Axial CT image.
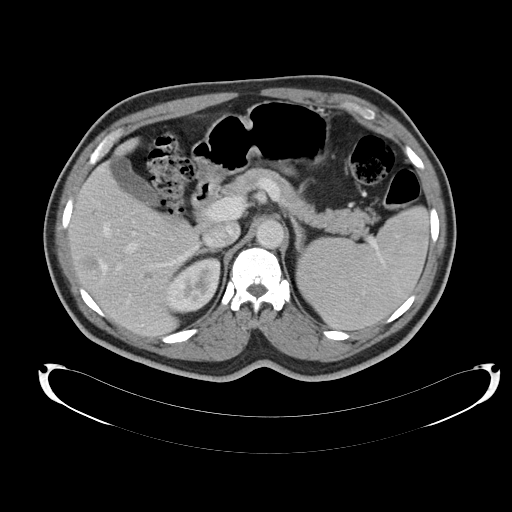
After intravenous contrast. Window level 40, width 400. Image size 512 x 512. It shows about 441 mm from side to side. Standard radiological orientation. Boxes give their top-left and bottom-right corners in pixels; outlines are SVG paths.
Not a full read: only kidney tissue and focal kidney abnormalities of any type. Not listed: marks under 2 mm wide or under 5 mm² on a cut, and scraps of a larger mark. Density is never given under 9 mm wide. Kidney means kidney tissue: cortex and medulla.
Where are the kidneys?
Right kidney x1=164 y1=257 x2=222 y2=314; the slice crosses its upper pole. No left kidney on this image.
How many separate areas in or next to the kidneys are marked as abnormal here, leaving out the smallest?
None to list on this cut.